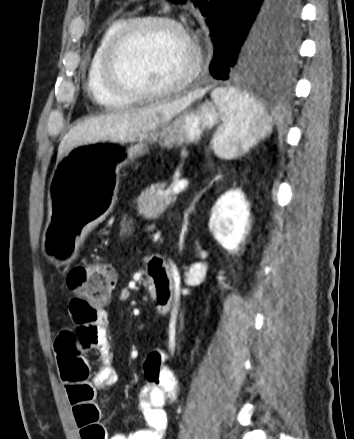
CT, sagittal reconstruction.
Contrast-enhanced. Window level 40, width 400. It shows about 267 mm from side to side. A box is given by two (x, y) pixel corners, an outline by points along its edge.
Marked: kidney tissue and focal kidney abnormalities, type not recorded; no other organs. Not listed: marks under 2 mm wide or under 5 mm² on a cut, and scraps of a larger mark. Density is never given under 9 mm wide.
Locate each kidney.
Left kidney tissue: (207, 188)-(251, 254).
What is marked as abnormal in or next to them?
No focal abnormality is marked in the left kidney on this image.